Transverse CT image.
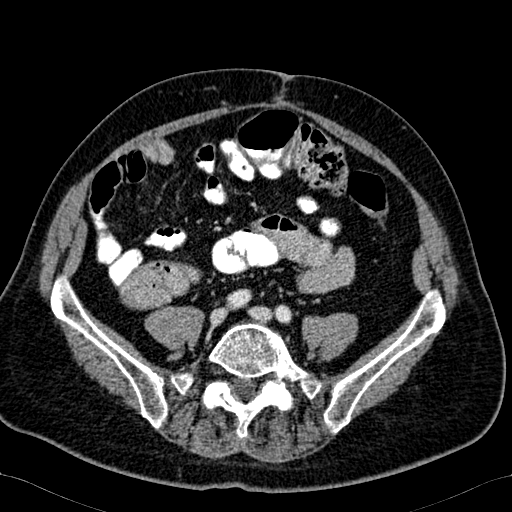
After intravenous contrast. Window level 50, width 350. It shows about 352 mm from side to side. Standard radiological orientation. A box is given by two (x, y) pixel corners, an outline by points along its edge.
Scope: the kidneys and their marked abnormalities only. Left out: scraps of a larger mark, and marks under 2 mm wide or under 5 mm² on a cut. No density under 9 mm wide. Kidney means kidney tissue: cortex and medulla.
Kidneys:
No kidney is on this slice, which lies about 4 cm below the level of the kidney.